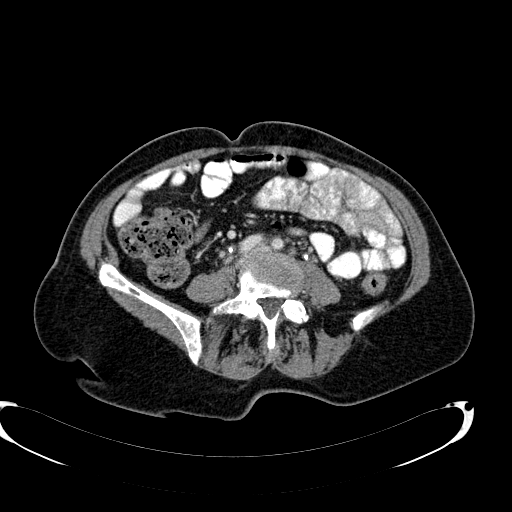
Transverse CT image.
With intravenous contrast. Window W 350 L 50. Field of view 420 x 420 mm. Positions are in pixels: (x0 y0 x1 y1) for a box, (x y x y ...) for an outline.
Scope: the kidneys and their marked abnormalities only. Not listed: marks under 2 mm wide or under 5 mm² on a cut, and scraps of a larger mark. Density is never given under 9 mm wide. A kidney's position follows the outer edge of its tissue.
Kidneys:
No kidney is on this slice, which lies roughly 4 cm below the level of the kidneys.